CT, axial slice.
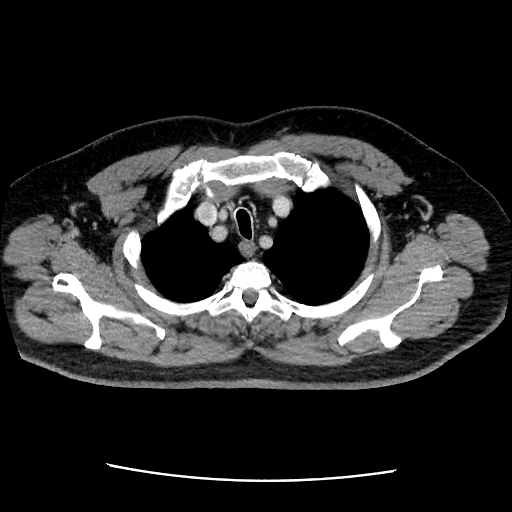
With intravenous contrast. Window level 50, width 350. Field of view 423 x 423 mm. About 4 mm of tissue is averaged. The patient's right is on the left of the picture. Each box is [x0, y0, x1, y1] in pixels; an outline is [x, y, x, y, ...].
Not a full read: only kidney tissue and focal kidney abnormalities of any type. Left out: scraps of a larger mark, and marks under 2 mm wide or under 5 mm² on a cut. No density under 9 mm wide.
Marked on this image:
No kidney is on this slice, which lies about 24 cm above the level of the kidneys.